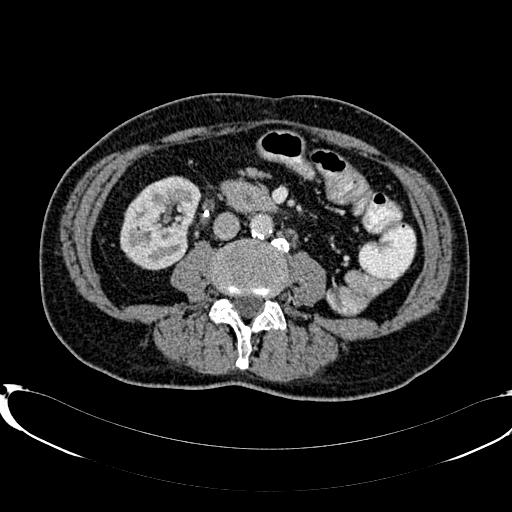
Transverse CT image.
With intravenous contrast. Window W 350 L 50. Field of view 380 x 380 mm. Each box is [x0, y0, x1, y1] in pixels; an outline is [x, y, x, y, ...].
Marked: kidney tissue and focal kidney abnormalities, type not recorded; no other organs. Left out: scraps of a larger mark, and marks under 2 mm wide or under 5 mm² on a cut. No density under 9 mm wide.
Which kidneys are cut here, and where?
The right renal parenchyma is at [119, 174, 203, 273]. The left kidney is absent.
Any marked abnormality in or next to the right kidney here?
None to list on this cut.
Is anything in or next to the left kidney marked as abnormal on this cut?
No.